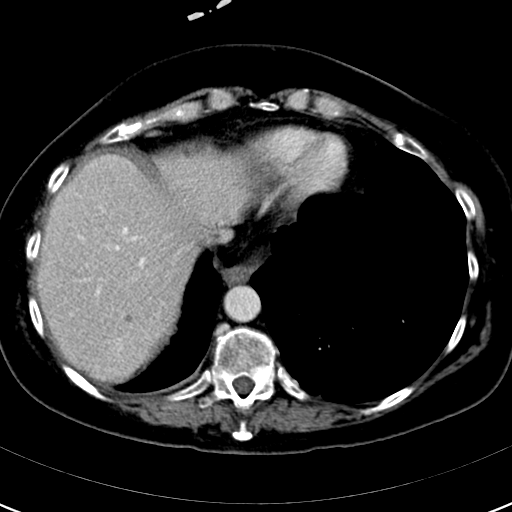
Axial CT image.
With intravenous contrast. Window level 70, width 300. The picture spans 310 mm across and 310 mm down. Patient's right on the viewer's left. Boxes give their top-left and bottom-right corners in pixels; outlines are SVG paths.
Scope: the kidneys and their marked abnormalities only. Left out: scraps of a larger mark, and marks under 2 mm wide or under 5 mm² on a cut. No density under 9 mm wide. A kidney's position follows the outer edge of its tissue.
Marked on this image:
No kidney is on this slice, which lies about 5 cm above the level of the kidneys.